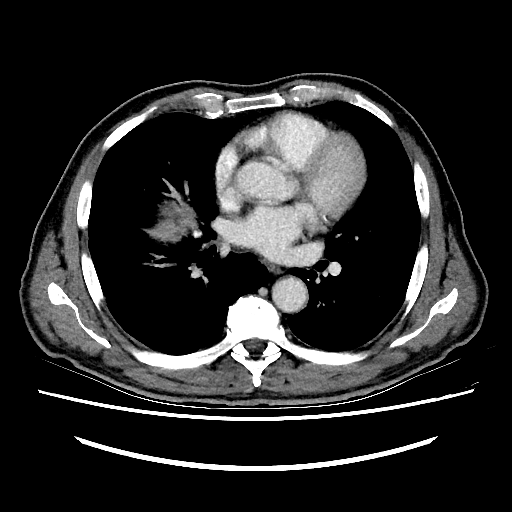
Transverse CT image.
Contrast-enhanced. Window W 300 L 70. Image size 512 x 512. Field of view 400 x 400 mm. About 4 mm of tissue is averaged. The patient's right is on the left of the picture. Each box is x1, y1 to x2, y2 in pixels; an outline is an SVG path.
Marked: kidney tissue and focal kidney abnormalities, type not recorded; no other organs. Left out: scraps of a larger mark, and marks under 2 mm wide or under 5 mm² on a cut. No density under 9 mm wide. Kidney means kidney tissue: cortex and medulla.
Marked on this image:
No kidney is on this slice, which lies roughly 10 cm above the level of the kidneys.